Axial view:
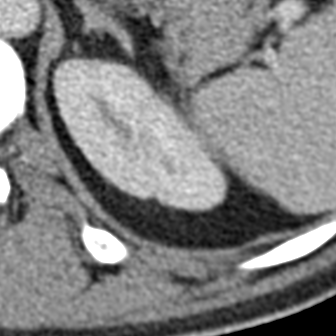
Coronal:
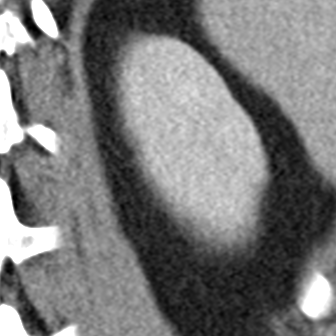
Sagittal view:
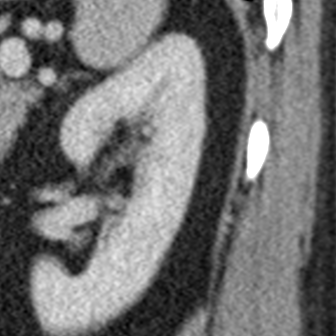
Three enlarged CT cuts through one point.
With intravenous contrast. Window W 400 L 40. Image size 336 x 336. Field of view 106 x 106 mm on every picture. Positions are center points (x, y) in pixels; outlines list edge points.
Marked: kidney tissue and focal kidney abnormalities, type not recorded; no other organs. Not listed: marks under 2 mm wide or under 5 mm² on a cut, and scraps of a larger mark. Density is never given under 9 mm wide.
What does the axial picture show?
Left kidney tissue: outline (68, 63) (113, 63) (125, 67) (140, 78) (156, 95) (165, 100) (176, 111) (179, 118) (185, 124) (190, 136) (221, 178) (221, 198) (214, 206) (204, 211) (183, 211) (175, 206) (162, 204) (158, 199) (140, 197) (132, 194) (128, 190) (114, 185) (109, 178) (102, 175) (94, 166) (93, 162) (85, 157) (82, 147) (77, 144) (75, 138) (70, 134) (63, 120) (63, 115) (59, 113) (55, 92) (55, 76); the slice crosses its upper pole.
The left kidney shows no marked abnormality here.
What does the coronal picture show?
Left kidney tissue: outline (156, 37) (169, 38) (179, 42) (192, 50) (205, 62) (225, 92) (238, 106) (259, 142) (265, 177) (256, 202) (255, 222) (247, 230) (219, 231) (206, 229) (198, 226) (189, 216) (180, 215) (152, 181) (140, 158) (138, 146) (129, 129) (124, 108) (125, 60) (135, 43).
No focal abnormality is marked in the left kidney on this image.
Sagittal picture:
Left kidney tissue: outline (177, 34) (184, 35) (194, 41) (203, 61) (205, 73) (204, 136) (200, 147) (195, 179) (185, 213) (156, 271) (140, 294) (126, 309) (105, 322) (82, 332) (54, 333) (43, 323) (35, 307) (32, 295) (33, 275) (43, 262) (53, 262) (73, 272) (80, 272) (88, 266) (108, 232) (126, 208) (134, 191) (137, 175) (149, 140) (149, 135) (139, 123) (122, 123) (103, 140) (90, 161) (83, 166) (74, 162) (63, 149) (62, 140) (65, 120) (70, 111) (88, 93) (109, 81) (118, 72) (147, 53) (166, 37).
The left kidney shows no marked abnormality here.